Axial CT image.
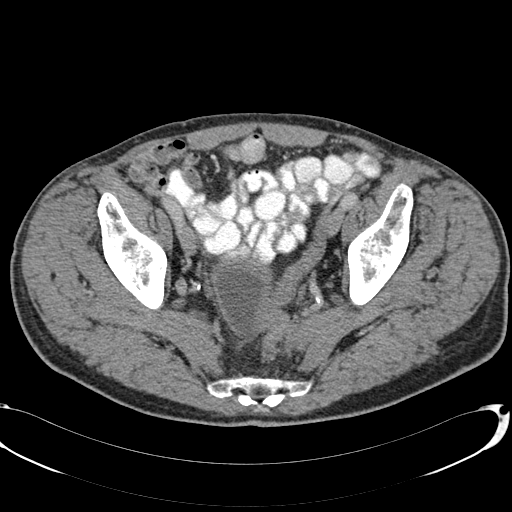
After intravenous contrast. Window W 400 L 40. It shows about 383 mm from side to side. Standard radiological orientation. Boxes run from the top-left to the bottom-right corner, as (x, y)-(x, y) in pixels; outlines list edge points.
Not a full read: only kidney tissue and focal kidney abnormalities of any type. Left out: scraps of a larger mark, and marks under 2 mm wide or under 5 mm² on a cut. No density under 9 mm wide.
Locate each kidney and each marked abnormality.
No kidney is on this slice, which lies roughly 6 cm below the level of the kidneys.